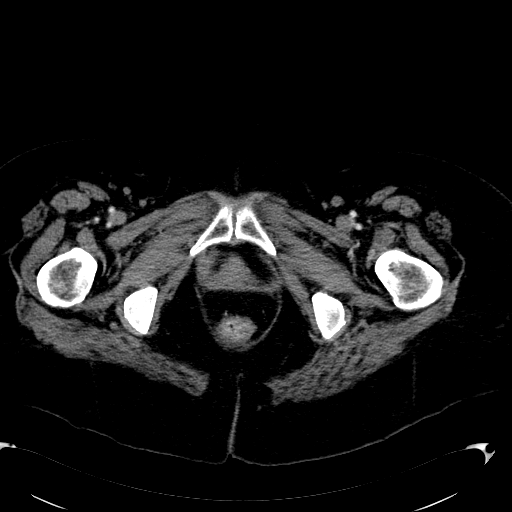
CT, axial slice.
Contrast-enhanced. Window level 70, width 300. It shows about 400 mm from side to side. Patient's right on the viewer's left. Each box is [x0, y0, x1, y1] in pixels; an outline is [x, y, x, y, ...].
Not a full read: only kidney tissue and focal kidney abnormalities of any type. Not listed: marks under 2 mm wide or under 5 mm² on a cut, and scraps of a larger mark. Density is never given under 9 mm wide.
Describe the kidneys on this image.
The slice lies below the level of the kidneys, by about 21 cm; no kidney tissue is cut.